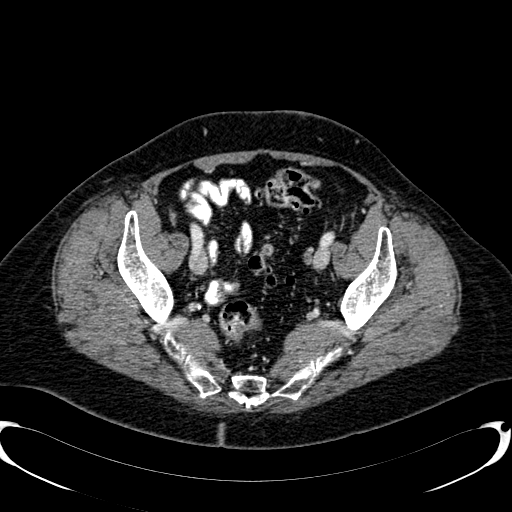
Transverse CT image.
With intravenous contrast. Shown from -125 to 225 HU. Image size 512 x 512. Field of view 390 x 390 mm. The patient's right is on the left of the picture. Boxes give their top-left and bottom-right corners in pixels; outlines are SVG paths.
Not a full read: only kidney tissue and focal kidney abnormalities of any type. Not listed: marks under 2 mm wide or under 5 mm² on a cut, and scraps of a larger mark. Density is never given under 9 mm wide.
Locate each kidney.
The slice lies below the level of the kidney, by roughly 11 cm; no kidney tissue is cut.
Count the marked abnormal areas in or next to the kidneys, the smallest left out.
None.